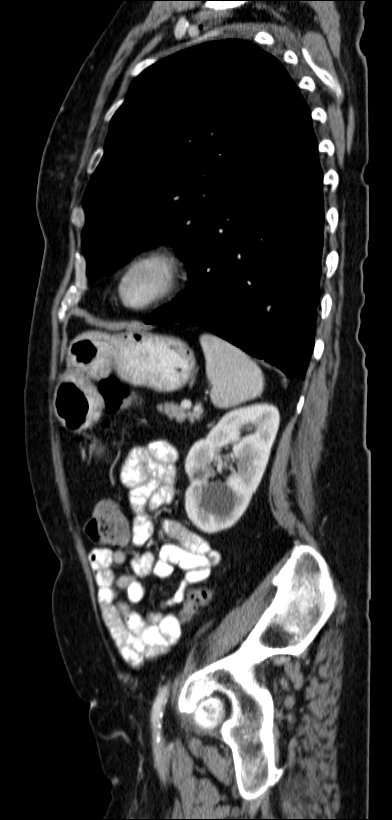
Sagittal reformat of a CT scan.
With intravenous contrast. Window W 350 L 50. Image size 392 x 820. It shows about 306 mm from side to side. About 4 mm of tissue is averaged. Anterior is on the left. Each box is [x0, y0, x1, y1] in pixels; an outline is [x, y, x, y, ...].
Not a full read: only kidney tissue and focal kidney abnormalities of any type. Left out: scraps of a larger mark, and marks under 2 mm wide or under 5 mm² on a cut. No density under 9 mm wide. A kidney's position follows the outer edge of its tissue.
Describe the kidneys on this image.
The left renal parenchyma is at [184, 402, 282, 535].
Focal lesion of the left kidney, anterior part, 0.9 x 0.7 cm, at [192, 469, 206, 480].
Focal lesion of the left kidney, lower third, 3.0 x 2.8 cm, at [199, 479, 238, 517]; mean about 10 HU, near water density.